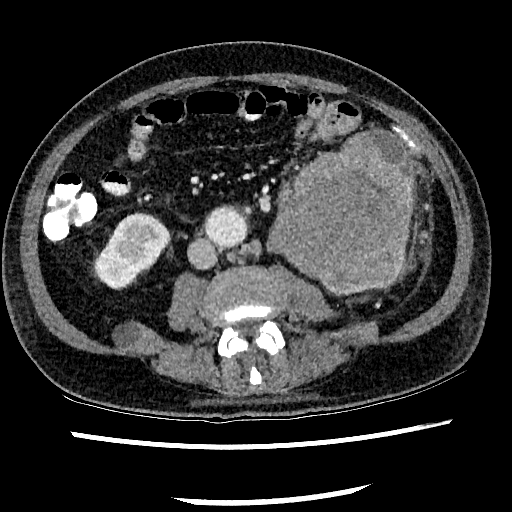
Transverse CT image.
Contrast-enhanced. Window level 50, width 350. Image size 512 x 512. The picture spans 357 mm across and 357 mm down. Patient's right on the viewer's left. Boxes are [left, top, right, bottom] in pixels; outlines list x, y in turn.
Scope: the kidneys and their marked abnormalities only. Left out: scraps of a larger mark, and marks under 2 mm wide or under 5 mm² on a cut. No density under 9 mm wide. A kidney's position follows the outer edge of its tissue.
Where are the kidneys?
Right kidney tissue: [93, 212, 171, 292], at the level of its lower pole. On the left, this cut meets only the focal abnormality; it joins the kidney tissue on other slices.
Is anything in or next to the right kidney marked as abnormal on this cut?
None to list on this cut.
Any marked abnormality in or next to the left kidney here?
Yes. Focal abnormality of the left kidney, 122 mm, outline [374, 129, 382, 129, 391, 133, 388, 134, 399, 138, 412, 151, 416, 161, 417, 186, 415, 195, 415, 211, 413, 214, 413, 221, 410, 227, 409, 239, 406, 244, 406, 253, 408, 255, 406, 259, 407, 273, 402, 283, 397, 285, 364, 293, 338, 295, 329, 292, 314, 278, 299, 271, 291, 264, 283, 254, 268, 251, 268, 240, 272, 224, 277, 216, 279, 196, 284, 186, 296, 176, 297, 172, 306, 165, 328, 152, 342, 150, 353, 137, 363, 134, 366, 132, 365, 131]; average density 60 HU.